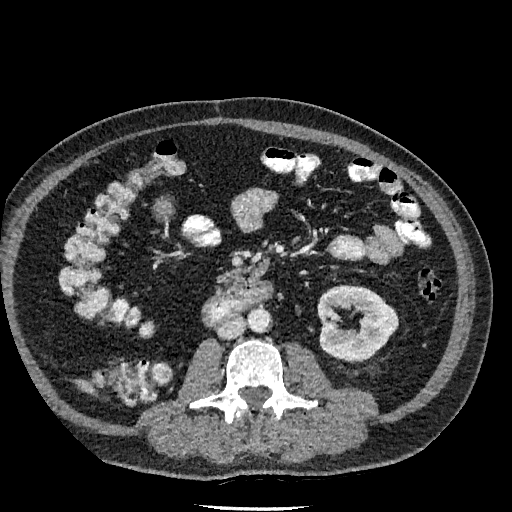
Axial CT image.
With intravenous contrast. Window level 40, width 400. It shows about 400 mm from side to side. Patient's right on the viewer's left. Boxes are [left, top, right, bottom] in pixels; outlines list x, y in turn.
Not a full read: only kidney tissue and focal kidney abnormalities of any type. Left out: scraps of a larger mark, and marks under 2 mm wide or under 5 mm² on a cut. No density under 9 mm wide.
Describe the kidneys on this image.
The right renal fossa holds no kidney. Left kidney tissue: [316, 284, 399, 362].
No focal lesion is recorded in the left kidney on this cut.